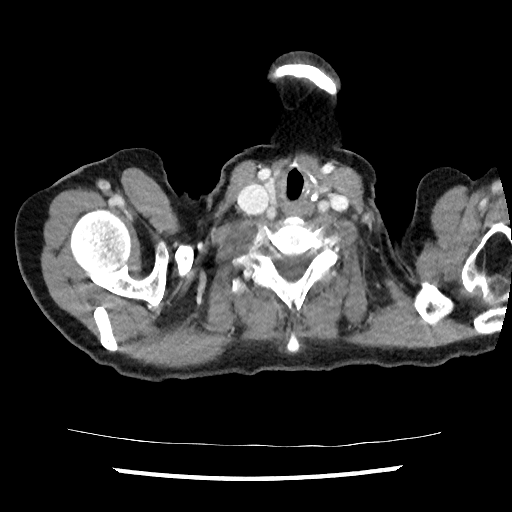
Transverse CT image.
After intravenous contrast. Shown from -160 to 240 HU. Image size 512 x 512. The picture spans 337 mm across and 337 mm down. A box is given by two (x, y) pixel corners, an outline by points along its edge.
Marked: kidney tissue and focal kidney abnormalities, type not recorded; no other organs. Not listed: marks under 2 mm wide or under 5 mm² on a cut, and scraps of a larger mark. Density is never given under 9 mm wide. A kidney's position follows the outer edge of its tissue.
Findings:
The slice lies above the level of the kidneys, by about 29 cm; no kidney tissue is cut.